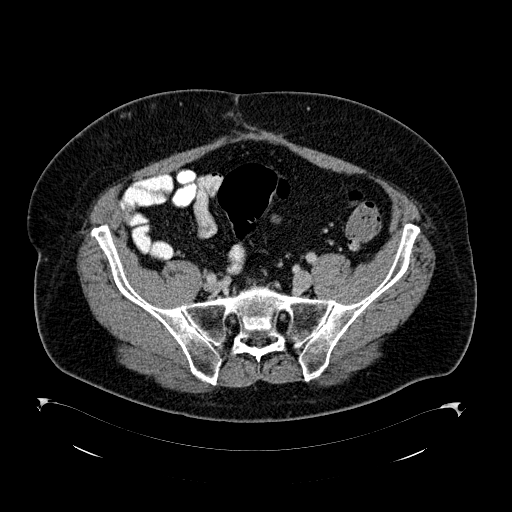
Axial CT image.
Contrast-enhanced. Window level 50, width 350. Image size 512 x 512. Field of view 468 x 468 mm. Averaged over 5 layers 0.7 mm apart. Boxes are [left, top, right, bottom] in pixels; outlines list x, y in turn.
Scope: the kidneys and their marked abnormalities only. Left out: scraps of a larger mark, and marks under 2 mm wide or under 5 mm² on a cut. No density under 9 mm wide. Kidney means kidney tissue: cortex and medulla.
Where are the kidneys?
This slice is about 11 cm below the level of the kidneys and shows no kidney.
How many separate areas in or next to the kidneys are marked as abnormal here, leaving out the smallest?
None.